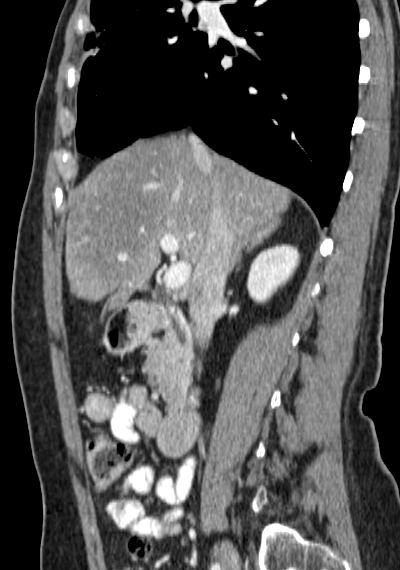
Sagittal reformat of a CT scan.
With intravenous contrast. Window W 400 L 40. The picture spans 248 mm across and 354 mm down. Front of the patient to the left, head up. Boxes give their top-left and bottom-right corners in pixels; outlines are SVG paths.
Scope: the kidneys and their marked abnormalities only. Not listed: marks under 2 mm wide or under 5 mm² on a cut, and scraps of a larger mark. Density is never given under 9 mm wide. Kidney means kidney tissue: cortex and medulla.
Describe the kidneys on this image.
The right renal parenchyma is at x1=245 y1=242 x2=301 y2=304.
No focal abnormality is marked in the right kidney on this image.